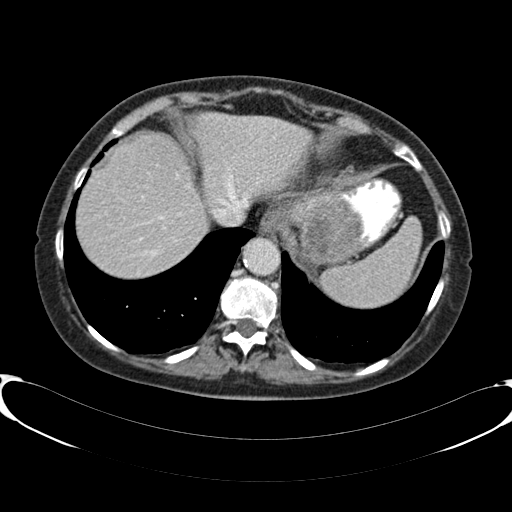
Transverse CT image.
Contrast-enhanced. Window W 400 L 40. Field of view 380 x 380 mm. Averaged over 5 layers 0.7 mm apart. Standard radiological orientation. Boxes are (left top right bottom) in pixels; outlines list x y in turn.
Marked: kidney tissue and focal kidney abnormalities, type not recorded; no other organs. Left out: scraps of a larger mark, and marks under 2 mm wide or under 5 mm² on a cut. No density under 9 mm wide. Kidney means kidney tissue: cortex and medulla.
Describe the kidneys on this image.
The slice lies above the level of the kidney, by roughly 7 cm; no kidney tissue is cut.